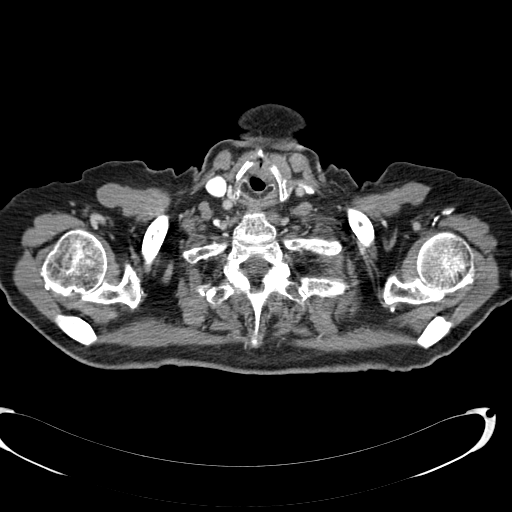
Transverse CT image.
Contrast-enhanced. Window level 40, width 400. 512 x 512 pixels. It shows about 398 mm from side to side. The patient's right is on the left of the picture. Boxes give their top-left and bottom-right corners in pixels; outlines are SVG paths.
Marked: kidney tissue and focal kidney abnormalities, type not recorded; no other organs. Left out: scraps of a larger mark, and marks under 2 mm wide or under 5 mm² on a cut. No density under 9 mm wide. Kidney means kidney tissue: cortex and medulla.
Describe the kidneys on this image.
This slice is about 26 cm above the level of the kidneys and shows no kidney.